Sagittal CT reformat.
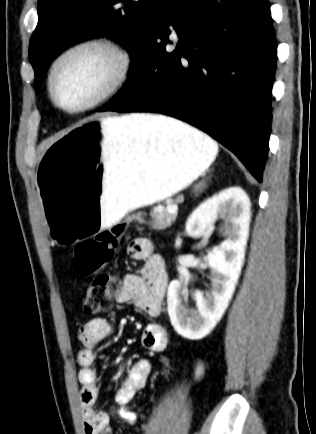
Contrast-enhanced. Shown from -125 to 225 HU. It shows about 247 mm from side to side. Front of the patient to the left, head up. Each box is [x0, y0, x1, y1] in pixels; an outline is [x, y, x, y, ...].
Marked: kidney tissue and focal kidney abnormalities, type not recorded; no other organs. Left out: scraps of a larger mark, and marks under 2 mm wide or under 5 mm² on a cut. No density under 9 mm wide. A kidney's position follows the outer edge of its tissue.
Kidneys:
Left kidney [164, 184, 253, 342].
The left kidney shows no marked lesion here.